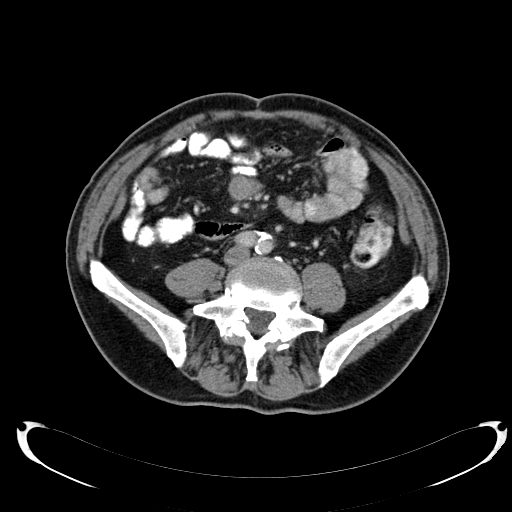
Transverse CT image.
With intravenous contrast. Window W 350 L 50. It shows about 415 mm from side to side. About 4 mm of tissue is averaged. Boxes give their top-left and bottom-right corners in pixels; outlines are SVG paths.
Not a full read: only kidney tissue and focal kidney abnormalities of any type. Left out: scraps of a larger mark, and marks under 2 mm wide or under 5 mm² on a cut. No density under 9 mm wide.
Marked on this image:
This slice is less than 3 cm below the level of the kidneys and shows no kidney.